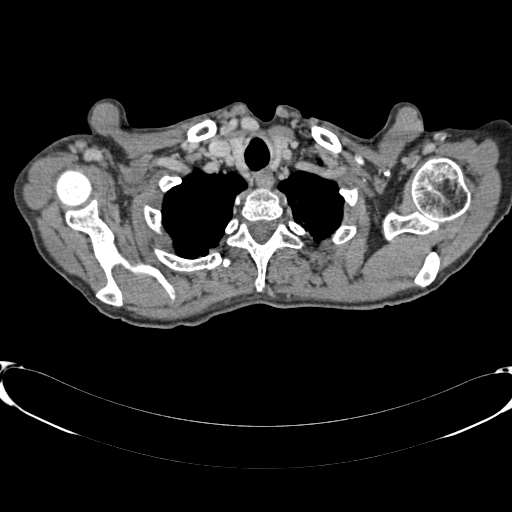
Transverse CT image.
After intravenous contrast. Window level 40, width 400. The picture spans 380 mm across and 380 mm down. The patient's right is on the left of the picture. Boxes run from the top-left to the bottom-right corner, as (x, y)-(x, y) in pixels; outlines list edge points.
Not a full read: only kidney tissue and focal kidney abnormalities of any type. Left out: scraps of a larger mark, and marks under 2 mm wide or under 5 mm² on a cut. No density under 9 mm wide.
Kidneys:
The slice lies above the level of the kidneys, by roughly 22 cm; no kidney tissue is cut.